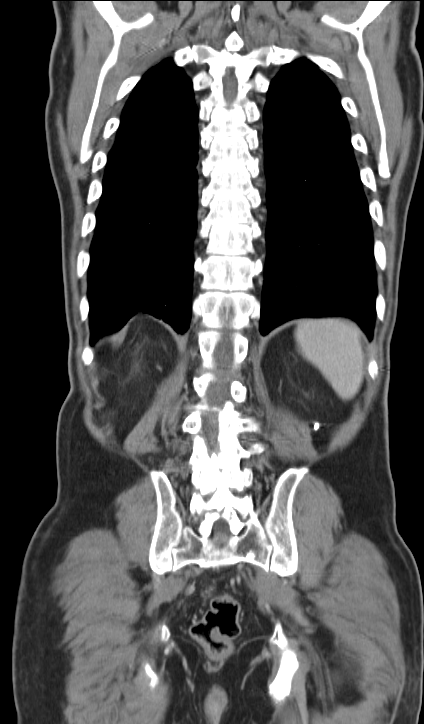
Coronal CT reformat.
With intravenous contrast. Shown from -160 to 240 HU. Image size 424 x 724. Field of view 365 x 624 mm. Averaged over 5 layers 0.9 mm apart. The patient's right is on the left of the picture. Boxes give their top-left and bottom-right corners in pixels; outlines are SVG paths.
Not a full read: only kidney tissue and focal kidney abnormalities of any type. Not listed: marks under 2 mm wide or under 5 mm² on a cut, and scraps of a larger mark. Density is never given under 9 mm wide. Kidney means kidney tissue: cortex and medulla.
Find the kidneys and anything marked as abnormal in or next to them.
No right kidney tissue is outlined on this cut, only the abnormality. No left kidney on this image.
- Abnormality of the right kidney, at x1=101 y1=376 x2=106 y2=382; seen only at its margin on this cut.